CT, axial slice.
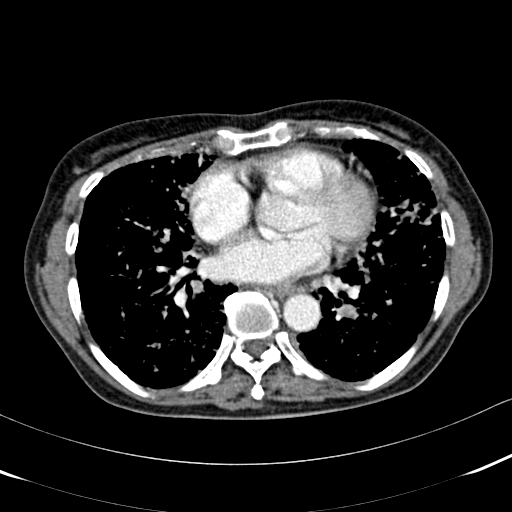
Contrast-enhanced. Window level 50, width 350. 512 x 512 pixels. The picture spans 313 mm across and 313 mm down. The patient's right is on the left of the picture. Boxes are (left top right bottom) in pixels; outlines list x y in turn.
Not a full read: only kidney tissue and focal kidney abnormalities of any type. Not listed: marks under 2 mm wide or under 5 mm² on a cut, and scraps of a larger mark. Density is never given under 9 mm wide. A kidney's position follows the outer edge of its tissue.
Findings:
This slice is roughly 8 cm above the level of the kidneys and shows no kidney.